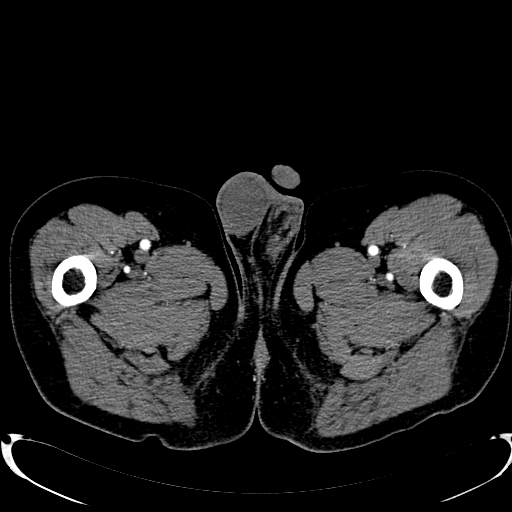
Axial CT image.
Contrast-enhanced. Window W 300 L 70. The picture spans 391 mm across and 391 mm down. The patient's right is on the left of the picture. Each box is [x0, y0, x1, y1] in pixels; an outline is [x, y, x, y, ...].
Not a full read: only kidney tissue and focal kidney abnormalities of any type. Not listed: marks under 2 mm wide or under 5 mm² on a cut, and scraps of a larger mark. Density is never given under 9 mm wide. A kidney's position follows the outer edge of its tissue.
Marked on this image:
The slice lies below the level of the kidney, by roughly 26 cm; no kidney tissue is cut.